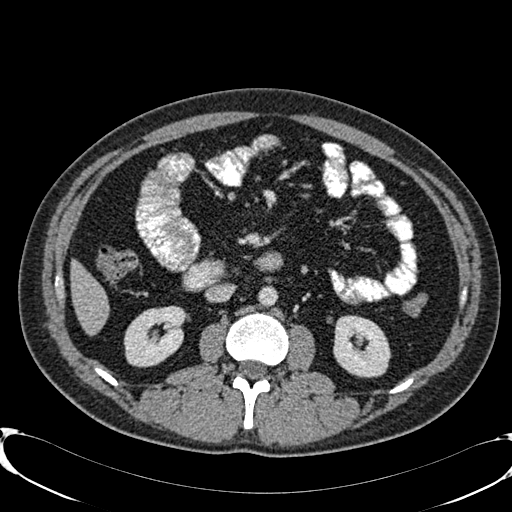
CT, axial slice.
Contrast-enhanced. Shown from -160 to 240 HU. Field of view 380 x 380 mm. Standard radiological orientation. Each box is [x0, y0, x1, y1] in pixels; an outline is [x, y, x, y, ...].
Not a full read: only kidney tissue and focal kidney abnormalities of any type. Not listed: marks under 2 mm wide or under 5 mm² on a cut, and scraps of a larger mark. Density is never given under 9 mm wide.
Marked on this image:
Right kidney tissue: outline [163, 307, 177, 307, 185, 313, 185, 319, 178, 326, 184, 332, 183, 344, 182, 343, 175, 352, 173, 352, 170, 356, 165, 358, 162, 362, 159, 362, 158, 364, 152, 366, 140, 366, 133, 364, 125, 357, 124, 336, 127, 332, 128, 327, 144, 311, 147, 311, 148, 309]. Left kidney tissue: outline [346, 315, 356, 315, 365, 319, 369, 319, 369, 321, 375, 323, 383, 331, 390, 348, 390, 362, 384, 374, 377, 377, 357, 376, 345, 369, 336, 359, 334, 355, 335, 327, 337, 325, 338, 319]; the slice crosses its lower pole.
No focal abnormality is marked in either kidney on this image.